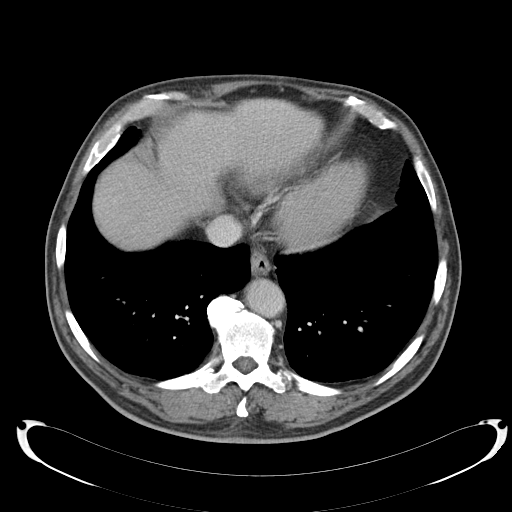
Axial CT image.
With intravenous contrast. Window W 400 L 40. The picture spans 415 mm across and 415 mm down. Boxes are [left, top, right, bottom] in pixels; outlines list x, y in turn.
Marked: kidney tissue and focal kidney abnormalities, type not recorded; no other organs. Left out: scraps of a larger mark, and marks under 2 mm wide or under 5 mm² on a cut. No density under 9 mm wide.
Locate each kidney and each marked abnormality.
This slice is roughly 8 cm above the level of the kidneys and shows no kidney.